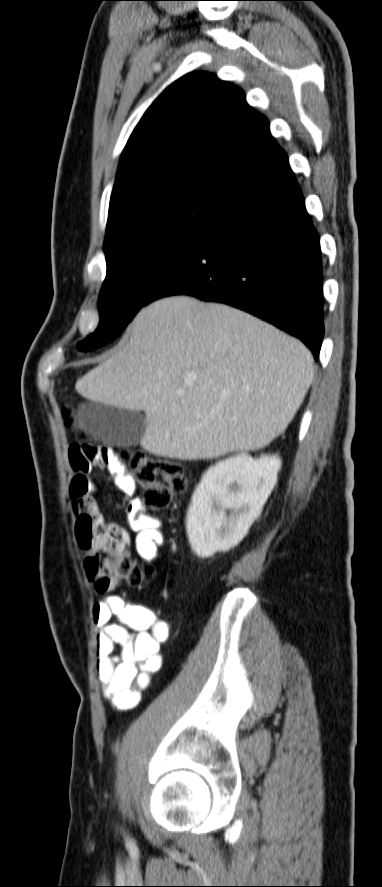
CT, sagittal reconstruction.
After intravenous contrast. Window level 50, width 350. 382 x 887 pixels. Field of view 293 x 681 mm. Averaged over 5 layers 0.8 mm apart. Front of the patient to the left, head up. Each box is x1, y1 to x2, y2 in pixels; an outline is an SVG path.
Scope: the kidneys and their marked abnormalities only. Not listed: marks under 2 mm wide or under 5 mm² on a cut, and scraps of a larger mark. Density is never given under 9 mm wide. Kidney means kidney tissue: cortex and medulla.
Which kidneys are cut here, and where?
Right kidney tissue: outline M235 455H246L254 459L262 455L278 456L281 459V467L277 473V482L271 494L266 500L260 516L253 523L242 541L229 551L223 553H216L211 557L201 558L192 550L187 534V513L191 504L192 496L196 487L209 467Z.
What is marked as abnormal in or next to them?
No lesion is recorded in the right kidney on this cut.